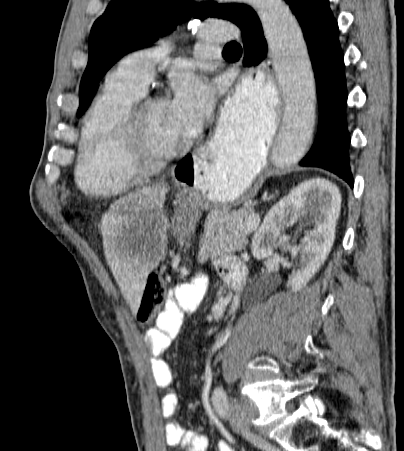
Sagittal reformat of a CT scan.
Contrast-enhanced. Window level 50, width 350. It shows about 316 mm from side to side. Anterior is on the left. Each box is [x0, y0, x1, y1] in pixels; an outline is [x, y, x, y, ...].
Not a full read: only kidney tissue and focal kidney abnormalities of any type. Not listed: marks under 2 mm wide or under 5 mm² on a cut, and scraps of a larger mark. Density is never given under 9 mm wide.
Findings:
The left renal parenchyma is at [250, 177, 343, 294].
No abnormality is recorded in the left kidney on this cut.